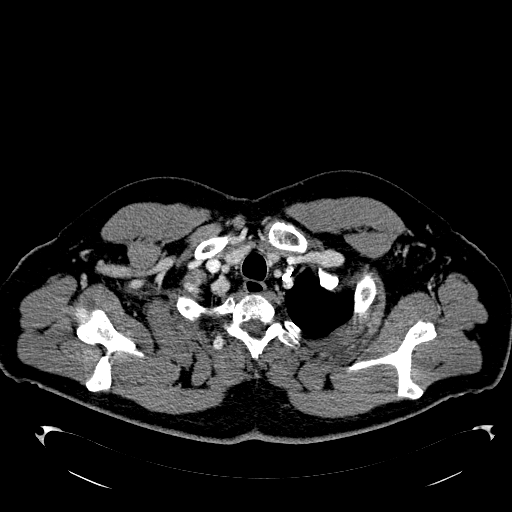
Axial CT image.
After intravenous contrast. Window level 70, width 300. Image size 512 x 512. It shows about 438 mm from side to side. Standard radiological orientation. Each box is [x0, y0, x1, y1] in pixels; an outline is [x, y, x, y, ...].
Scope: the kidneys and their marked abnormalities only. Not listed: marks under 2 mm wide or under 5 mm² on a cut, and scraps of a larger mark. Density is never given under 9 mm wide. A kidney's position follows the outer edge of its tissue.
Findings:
This slice is roughly 27 cm above the level of the kidneys and shows no kidney.